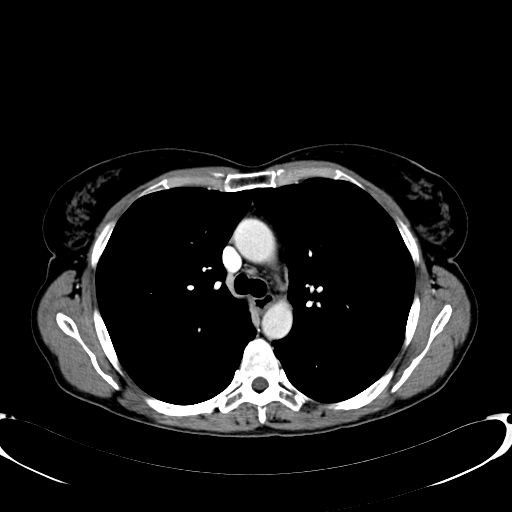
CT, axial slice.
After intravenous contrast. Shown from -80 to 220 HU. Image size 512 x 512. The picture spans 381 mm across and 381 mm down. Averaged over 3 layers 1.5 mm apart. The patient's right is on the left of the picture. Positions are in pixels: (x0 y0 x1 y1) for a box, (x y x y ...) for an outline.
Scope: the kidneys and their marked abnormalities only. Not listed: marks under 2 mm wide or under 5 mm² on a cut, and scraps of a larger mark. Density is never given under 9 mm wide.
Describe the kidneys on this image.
This slice is roughly 18 cm above the level of the kidneys and shows no kidney.